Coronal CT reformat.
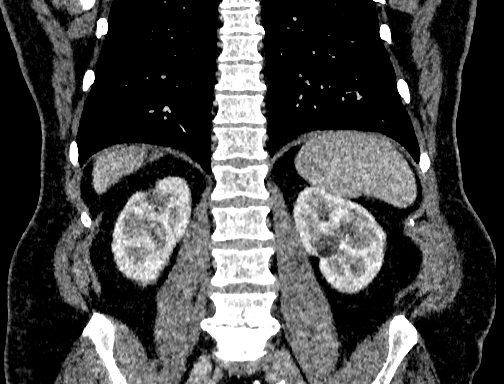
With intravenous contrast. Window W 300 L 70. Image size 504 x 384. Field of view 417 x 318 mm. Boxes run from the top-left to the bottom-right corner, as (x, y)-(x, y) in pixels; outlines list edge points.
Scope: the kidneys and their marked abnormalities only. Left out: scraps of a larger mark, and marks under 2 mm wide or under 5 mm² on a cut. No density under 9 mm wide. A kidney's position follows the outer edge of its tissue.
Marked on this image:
The right renal parenchyma is at (110, 174)-(193, 285). Left kidney tissue: outline (306, 188) (322, 189) (339, 198) (343, 198) (362, 205) (371, 213) (385, 232) (387, 245) (385, 248) (384, 265) (382, 270) (372, 283) (358, 294) (345, 294) (343, 292) (336, 290) (326, 280) (320, 271) (320, 257) (329, 257) (335, 254) (338, 250) (339, 239) (336, 236) (323, 236) (320, 239) (319, 242) (315, 245) (318, 256) (310, 255) (304, 246) (296, 226) (295, 220) (293, 218) (293, 213) (301, 191).
The left kidney has a focal abnormality of 22 x 18 mm, medial middle third, at (314, 235)-(340, 258); mean about 15 HU, hypodense to the adjacent parenchyma (110 HU).
The right kidney shows no marked focal abnormality here.